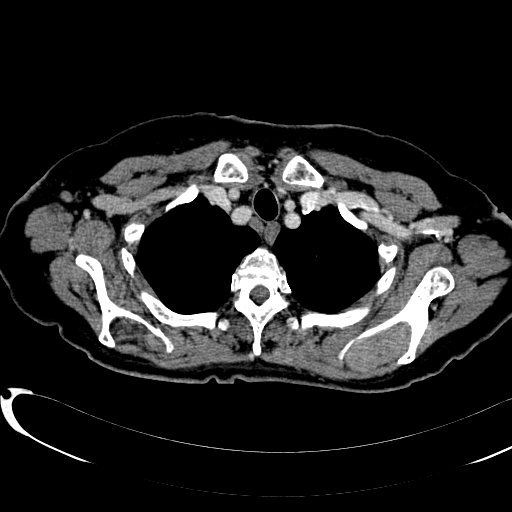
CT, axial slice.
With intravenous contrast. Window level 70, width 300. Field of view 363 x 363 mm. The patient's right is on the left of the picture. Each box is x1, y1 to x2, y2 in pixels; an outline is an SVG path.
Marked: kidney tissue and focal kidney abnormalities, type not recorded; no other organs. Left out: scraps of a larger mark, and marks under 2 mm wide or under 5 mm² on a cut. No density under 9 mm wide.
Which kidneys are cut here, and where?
The slice lies above the level of the kidneys, by about 23 cm; no kidney tissue is cut.
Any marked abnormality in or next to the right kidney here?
No.
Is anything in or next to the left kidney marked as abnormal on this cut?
No.